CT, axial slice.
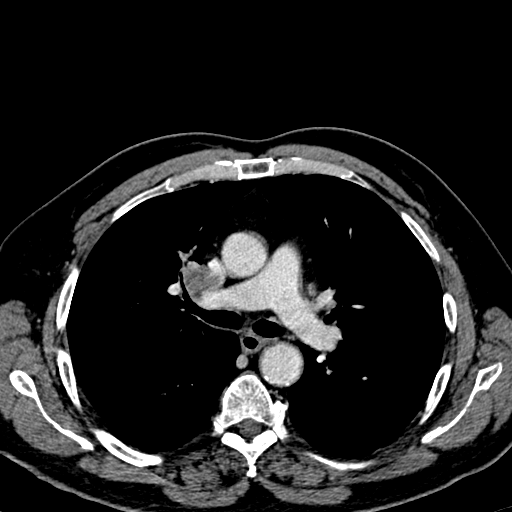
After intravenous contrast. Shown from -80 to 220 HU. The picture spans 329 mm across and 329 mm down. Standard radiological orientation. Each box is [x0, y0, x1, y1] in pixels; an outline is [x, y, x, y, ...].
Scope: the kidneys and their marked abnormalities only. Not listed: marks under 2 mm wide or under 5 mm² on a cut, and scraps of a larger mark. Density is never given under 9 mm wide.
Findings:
The slice lies above the level of the kidneys, by about 13 cm; no kidney tissue is cut.